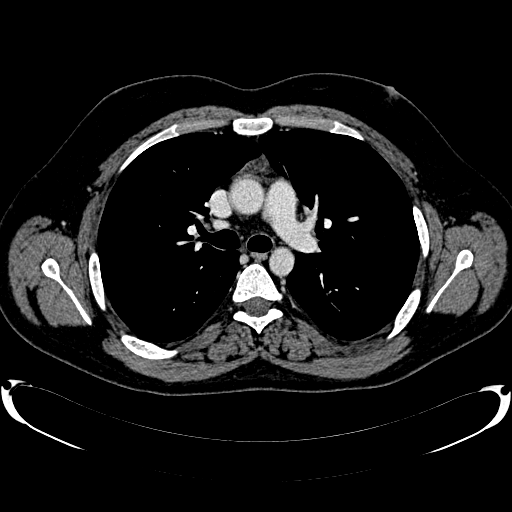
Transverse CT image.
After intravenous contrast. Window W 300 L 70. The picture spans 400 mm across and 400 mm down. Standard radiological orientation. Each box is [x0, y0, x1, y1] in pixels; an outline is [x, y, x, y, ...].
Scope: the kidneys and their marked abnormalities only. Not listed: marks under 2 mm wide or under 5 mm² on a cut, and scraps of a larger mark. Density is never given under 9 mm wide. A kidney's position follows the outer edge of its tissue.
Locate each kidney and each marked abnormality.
This slice is roughly 18 cm above the level of the kidneys and shows no kidney.